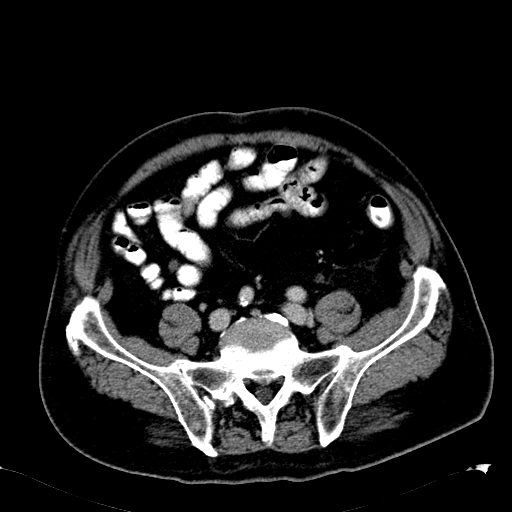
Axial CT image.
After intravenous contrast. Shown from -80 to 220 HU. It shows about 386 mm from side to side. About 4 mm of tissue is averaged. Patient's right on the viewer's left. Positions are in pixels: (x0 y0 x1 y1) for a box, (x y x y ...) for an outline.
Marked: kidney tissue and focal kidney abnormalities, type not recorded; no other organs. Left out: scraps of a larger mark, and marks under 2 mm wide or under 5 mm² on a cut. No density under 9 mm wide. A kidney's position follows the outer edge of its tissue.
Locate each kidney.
The slice lies below the level of the kidney, by roughly 4 cm; no kidney tissue is cut.
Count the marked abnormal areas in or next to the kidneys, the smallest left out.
None.